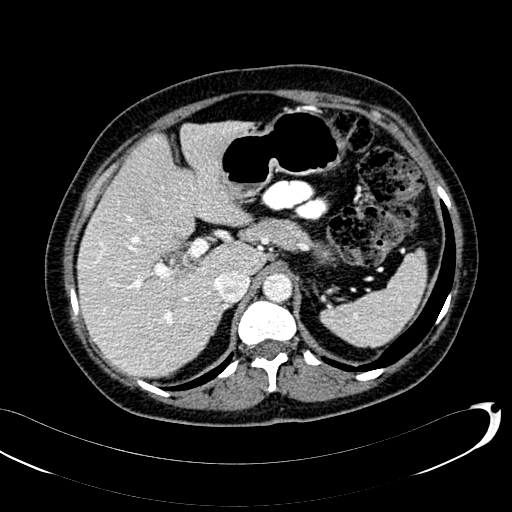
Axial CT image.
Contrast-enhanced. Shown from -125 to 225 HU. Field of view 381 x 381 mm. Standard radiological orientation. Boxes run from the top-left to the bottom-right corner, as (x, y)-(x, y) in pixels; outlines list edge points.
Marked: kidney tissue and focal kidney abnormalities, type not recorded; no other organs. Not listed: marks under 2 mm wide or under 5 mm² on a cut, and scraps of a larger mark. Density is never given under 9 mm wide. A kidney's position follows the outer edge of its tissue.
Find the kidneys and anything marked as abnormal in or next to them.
No kidney is on this slice, which lies less than 3 cm above the level of the kidneys.